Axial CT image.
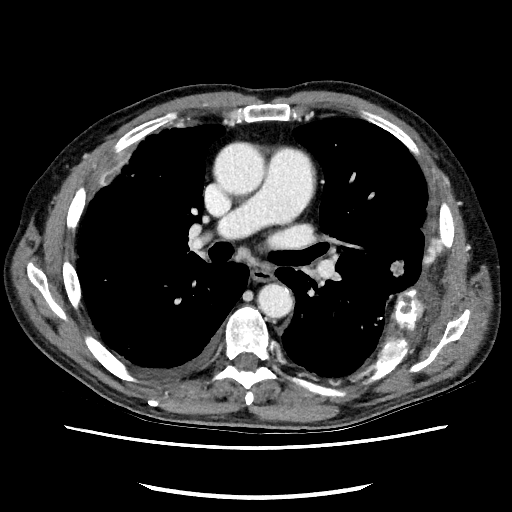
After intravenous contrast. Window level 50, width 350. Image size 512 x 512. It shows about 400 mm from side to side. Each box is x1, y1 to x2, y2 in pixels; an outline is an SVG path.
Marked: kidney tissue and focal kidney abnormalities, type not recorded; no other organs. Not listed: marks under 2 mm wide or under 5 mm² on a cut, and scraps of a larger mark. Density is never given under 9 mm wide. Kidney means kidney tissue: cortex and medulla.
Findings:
This slice is about 13 cm above the level of the kidneys and shows no kidney.